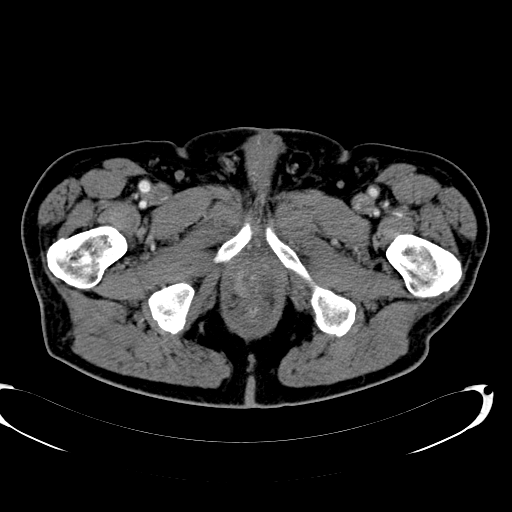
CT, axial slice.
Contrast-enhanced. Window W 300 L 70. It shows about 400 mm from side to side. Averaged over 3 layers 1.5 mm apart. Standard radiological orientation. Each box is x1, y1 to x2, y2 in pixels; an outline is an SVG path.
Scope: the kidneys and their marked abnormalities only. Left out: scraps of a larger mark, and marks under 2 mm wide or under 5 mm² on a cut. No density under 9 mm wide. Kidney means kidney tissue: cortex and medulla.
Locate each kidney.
The slice lies below the level of the kidney, by roughly 21 cm; no kidney tissue is cut.
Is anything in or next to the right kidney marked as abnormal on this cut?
No.
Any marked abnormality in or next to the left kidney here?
No.